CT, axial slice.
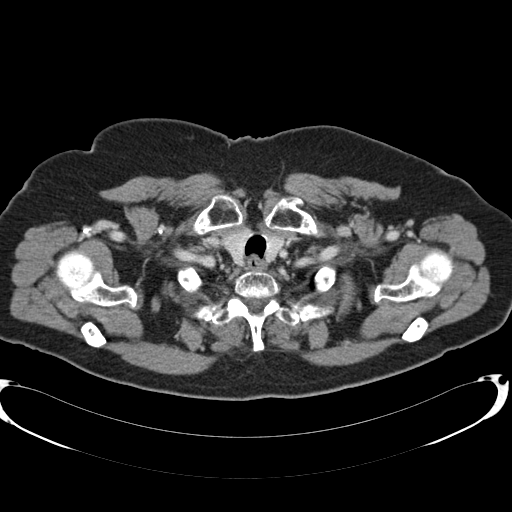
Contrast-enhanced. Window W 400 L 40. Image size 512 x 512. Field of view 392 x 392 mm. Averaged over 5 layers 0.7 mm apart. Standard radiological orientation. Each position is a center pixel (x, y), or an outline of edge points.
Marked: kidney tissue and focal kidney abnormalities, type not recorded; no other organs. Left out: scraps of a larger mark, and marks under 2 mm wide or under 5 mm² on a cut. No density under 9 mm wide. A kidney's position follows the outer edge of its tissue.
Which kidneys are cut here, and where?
This slice is about 22 cm above the level of the kidneys and shows no kidney.
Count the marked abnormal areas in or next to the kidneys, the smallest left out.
None.